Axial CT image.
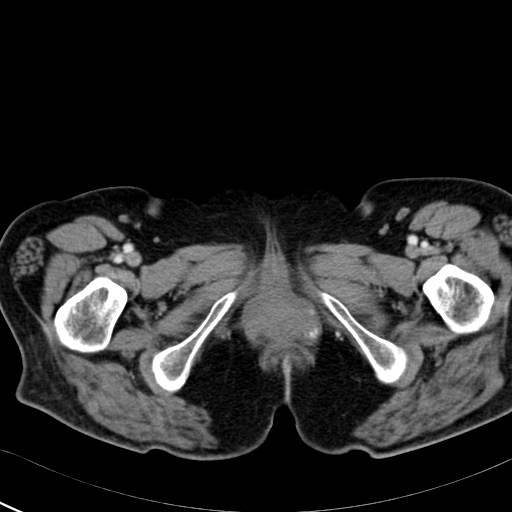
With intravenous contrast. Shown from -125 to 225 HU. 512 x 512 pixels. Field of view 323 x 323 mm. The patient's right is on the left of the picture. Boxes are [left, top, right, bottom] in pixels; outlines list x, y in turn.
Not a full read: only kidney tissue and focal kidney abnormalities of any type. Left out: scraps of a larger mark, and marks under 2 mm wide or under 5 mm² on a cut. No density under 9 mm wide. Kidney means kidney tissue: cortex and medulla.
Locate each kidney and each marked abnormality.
No kidney is on this slice, which lies about 21 cm below the level of the kidneys.